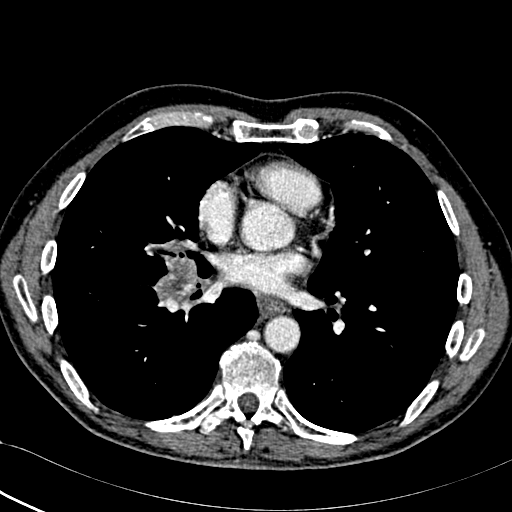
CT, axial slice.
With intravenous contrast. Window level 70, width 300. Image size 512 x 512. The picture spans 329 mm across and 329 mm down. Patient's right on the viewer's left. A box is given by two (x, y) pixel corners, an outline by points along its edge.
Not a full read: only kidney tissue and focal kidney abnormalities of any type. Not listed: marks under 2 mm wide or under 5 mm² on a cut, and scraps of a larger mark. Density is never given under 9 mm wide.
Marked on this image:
The slice lies above the level of the kidney, by roughly 11 cm; no kidney tissue is cut.